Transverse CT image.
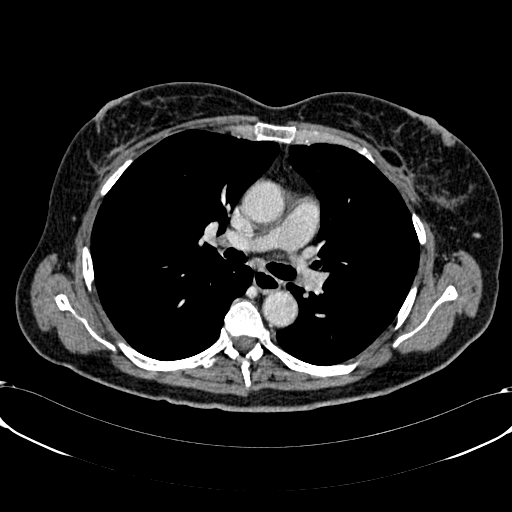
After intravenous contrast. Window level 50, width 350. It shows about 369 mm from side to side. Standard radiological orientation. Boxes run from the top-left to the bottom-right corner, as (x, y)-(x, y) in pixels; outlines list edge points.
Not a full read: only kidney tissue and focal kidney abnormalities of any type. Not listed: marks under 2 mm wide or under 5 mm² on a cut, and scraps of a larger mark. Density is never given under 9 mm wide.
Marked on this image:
This slice is roughly 15 cm above the level of the kidneys and shows no kidney.